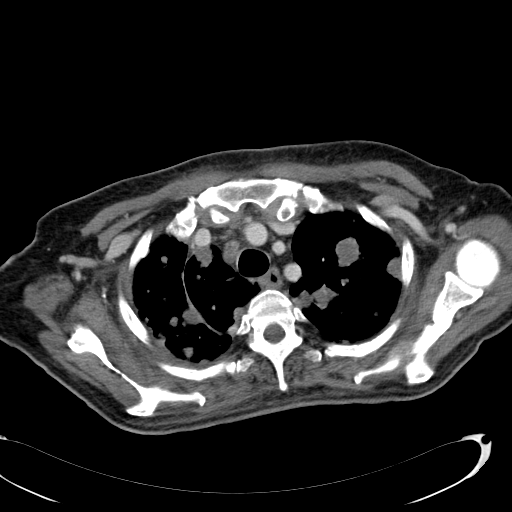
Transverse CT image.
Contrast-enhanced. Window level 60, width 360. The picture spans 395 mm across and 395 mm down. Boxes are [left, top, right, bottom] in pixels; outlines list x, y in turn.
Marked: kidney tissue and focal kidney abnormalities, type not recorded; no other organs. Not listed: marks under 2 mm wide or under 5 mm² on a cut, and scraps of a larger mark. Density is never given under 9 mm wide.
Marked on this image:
This slice is roughly 21 cm above the level of the kidneys and shows no kidney.